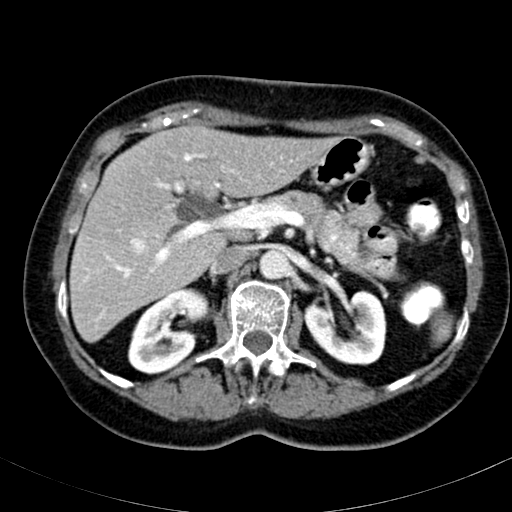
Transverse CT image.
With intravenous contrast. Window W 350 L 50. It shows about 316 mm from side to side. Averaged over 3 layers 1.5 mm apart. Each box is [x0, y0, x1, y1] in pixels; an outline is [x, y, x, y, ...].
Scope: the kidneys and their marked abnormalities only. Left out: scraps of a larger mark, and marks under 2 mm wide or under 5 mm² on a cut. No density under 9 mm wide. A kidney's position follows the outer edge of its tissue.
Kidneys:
The right renal parenchyma is at [127, 290, 208, 375]. Left kidney [304, 290, 388, 367], cut through its mid portion.
No abnormality is recorded in either kidney on this cut.